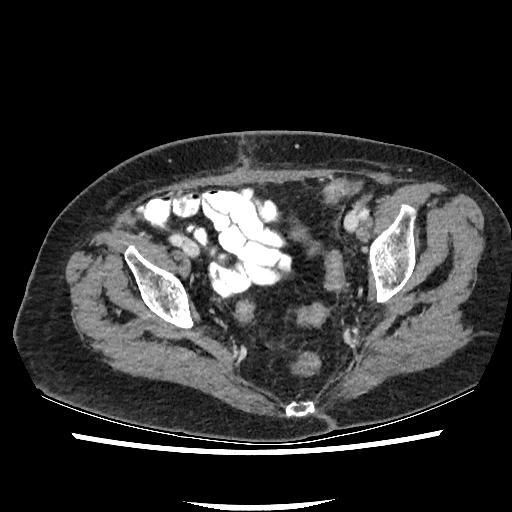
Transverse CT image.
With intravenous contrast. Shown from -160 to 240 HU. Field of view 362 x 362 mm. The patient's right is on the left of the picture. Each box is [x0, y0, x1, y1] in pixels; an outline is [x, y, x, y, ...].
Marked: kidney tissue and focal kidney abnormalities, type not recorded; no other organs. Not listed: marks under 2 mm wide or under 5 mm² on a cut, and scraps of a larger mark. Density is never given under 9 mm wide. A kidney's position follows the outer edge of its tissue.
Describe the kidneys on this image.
The slice lies below the level of the kidneys, by roughly 12 cm; no kidney tissue is cut.